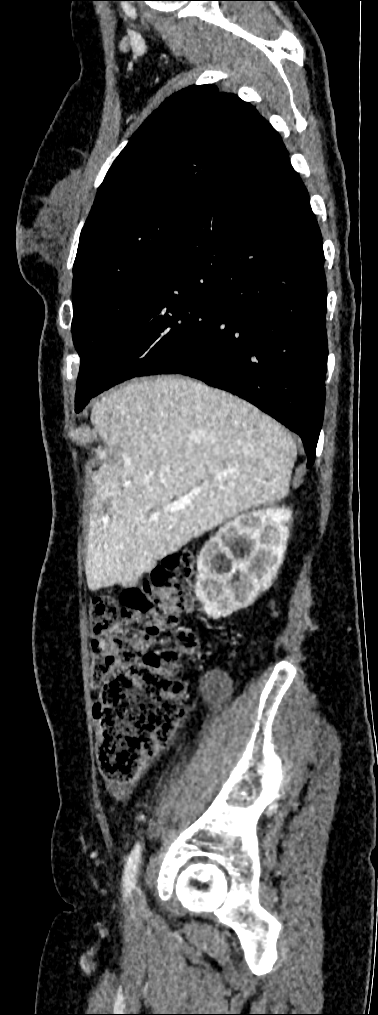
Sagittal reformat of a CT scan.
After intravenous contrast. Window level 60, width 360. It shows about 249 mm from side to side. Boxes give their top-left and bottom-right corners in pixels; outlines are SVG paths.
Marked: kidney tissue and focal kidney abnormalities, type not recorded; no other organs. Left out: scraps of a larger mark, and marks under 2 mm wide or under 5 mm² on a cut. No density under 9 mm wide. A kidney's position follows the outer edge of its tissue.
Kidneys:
The right renal parenchyma is at x1=193 y1=504 x2=295 y2=620.
No focal abnormality is marked in the right kidney on this image.